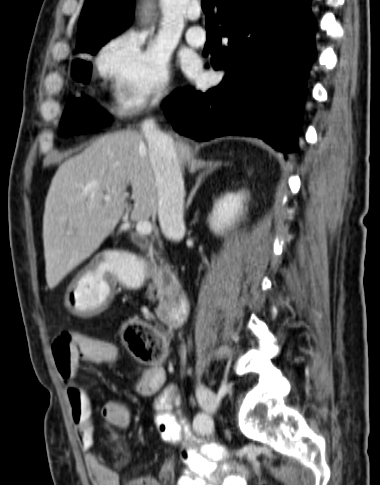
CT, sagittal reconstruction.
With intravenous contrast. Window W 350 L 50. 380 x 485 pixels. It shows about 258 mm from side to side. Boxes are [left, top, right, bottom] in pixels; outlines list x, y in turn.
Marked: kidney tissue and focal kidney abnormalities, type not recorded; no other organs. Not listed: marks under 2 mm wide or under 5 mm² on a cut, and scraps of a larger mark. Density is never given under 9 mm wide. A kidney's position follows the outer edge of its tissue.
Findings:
Right kidney tissue: outline [237, 193, 245, 193, 246, 195, 245, 210, 243, 212, 243, 216, 239, 221, 233, 226, 231, 226, 225, 232, 216, 232, 211, 225, 212, 213, 214, 211, 216, 204, 225, 195].
No lesion is recorded in the right kidney on this cut.